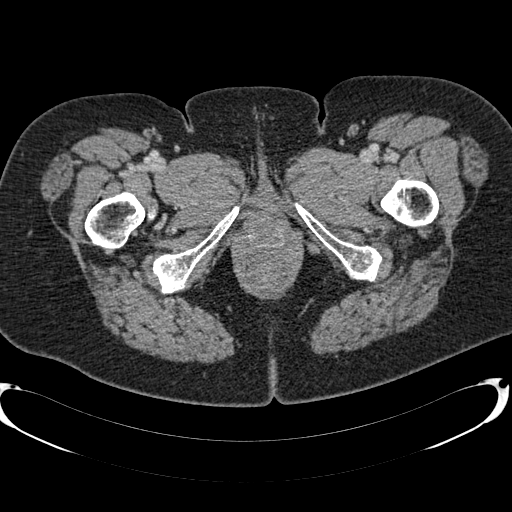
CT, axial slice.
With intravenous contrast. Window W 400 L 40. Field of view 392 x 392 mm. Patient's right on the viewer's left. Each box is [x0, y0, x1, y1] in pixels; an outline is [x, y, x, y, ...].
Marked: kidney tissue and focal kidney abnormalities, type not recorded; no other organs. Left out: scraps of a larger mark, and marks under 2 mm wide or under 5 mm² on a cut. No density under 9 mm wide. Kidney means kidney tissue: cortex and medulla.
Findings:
No kidney is on this slice, which lies roughly 21 cm below the level of the kidneys.